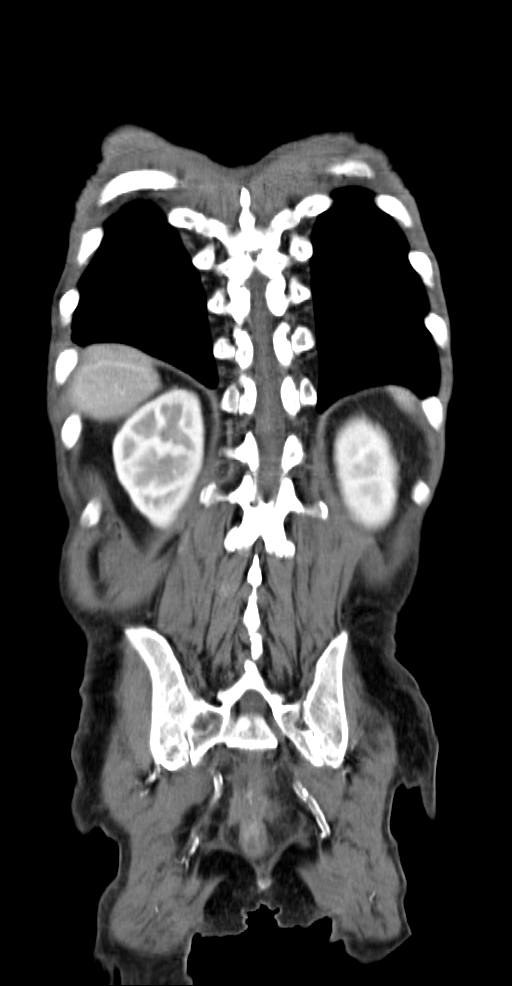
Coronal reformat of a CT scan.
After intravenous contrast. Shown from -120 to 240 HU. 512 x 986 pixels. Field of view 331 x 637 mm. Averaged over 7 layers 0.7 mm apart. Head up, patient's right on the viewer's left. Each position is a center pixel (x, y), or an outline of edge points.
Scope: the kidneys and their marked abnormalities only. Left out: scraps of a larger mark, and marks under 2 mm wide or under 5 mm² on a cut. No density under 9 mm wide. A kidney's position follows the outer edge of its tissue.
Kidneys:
Right kidney tissue: outline (181, 387) (187, 388) (198, 400) (202, 412) (204, 449) (201, 459) (200, 471) (190, 488) (188, 496) (175, 517) (170, 520) (166, 525) (159, 525) (154, 523) (135, 505) (128, 491) (121, 484) (119, 475) (116, 470) (116, 464) (114, 459) (114, 441) (118, 432) (137, 410) (145, 404) (154, 401) (171, 388). Left kidney tissue: outline (350, 422) (365, 422) (367, 424) (379, 428) (384, 441) (390, 447) (393, 454) (395, 493) (392, 500) (392, 510) (389, 516) (378, 527) (369, 527) (356, 518) (350, 510) (350, 505) (344, 496) (337, 476) (336, 438) (340, 428).
No lesion is recorded in either kidney on this cut.